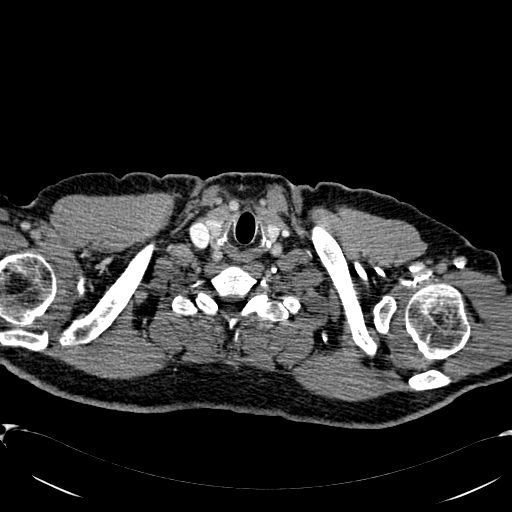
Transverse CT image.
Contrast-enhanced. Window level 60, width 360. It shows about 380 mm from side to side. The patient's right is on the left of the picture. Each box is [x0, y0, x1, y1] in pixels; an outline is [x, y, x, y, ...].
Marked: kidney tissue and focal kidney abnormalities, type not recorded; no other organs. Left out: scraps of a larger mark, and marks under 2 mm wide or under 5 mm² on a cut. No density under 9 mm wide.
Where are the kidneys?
The slice lies above the level of the kidney, by roughly 30 cm; no kidney tissue is cut.
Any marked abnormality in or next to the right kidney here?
No.
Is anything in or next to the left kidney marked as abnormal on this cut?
No.